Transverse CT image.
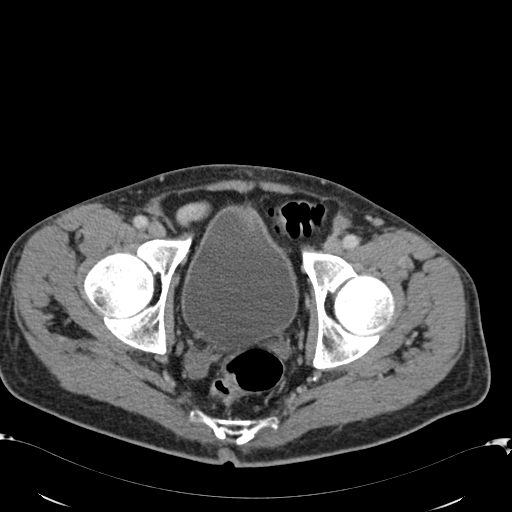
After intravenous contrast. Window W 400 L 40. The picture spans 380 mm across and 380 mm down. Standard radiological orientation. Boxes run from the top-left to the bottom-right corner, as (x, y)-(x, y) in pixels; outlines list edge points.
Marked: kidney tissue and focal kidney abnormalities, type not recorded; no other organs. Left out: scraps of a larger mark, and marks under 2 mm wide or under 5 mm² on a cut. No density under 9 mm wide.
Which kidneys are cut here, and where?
No kidney is on this slice, which lies roughly 9 cm below the level of the kidneys.
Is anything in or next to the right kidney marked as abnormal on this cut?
No.
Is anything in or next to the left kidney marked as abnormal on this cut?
No.